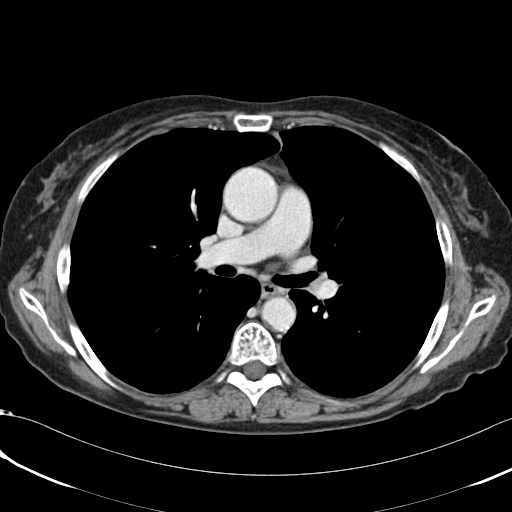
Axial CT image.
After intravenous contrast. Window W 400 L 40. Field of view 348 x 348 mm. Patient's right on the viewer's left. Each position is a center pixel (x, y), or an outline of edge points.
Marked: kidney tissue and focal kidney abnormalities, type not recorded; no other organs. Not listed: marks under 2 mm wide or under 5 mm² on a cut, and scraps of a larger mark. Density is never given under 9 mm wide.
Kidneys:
No kidney is on this slice, which lies about 15 cm above the level of the kidneys.